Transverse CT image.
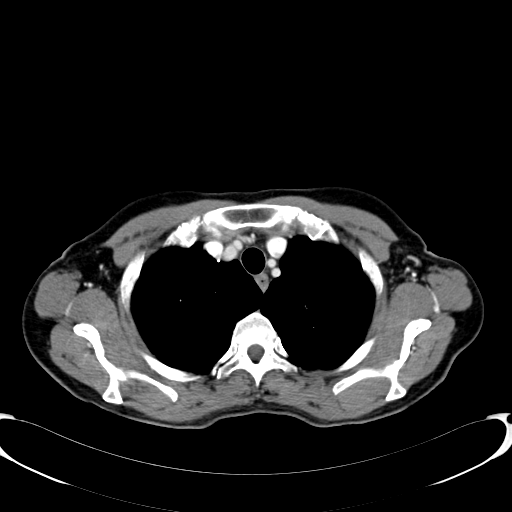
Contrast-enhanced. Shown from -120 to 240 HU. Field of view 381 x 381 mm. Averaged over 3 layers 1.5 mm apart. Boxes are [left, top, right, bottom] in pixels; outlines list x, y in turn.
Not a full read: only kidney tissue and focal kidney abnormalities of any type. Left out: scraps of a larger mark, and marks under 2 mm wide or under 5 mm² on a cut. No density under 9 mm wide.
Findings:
No kidney is on this slice, which lies roughly 24 cm above the level of the kidneys.